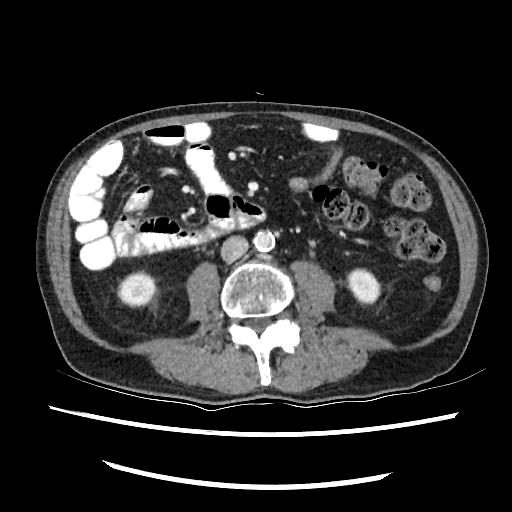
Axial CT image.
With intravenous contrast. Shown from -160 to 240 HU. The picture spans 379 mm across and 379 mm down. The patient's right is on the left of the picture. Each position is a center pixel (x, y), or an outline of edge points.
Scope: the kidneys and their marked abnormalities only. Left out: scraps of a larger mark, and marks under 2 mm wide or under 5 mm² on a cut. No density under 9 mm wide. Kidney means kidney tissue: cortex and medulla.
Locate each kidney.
Right kidney tissue: outline (136, 272) (150, 274) (154, 278) (155, 285) (157, 286) (153, 300) (149, 304) (143, 305) (142, 307) (131, 307) (130, 305) (124, 303) (120, 299) (119, 295) (120, 284) (122, 283) (124, 278), cut through its lower third. Left kidney tissue: outline (358, 267) (361, 267) (362, 269) (369, 270) (377, 278) (378, 283) (380, 284) (380, 296) (372, 304) (361, 303) (353, 295) (353, 293) (351, 292) (349, 288) (349, 274) (351, 270) (357, 269), cut through its lower third.
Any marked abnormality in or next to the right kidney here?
No. The right kidney shows no marked abnormality here.
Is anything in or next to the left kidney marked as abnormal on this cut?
No. No abnormality is recorded in the left kidney on this cut.